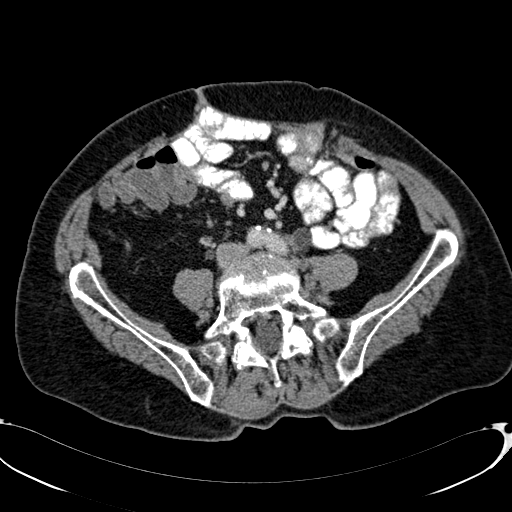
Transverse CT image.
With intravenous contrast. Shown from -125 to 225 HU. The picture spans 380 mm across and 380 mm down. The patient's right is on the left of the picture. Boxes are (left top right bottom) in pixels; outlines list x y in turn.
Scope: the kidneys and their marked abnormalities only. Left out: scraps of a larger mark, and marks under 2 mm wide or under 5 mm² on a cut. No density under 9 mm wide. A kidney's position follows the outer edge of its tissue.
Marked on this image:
The slice lies below the level of the kidneys, by less than 3 cm; no kidney tissue is cut.